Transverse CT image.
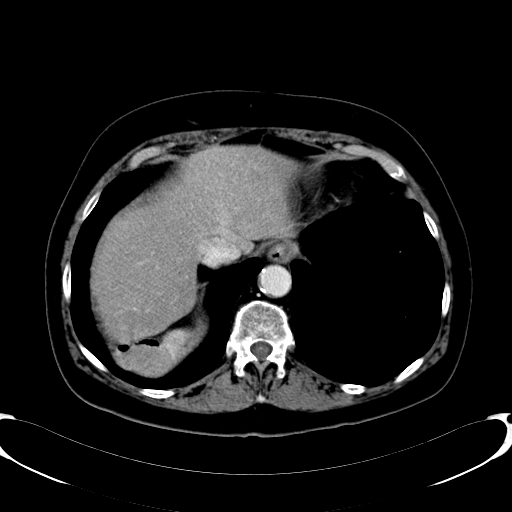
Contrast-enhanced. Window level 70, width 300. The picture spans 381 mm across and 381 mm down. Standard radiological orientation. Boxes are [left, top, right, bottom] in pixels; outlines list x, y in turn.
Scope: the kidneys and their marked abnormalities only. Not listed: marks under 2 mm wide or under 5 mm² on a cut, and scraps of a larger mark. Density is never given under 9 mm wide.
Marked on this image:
No kidney is on this slice, which lies less than 3 cm above the level of the kidney.